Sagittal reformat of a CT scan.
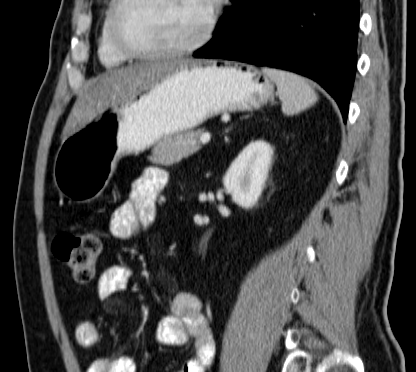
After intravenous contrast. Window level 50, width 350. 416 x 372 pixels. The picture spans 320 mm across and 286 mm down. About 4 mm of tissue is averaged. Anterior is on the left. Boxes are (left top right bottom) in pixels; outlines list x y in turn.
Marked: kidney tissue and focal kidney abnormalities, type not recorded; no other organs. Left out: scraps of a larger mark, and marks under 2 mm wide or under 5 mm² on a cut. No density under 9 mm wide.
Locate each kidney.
Left kidney (220 138 275 209).
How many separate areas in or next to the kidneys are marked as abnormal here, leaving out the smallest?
None.
No focal lesion is recorded in the left kidney on this cut.